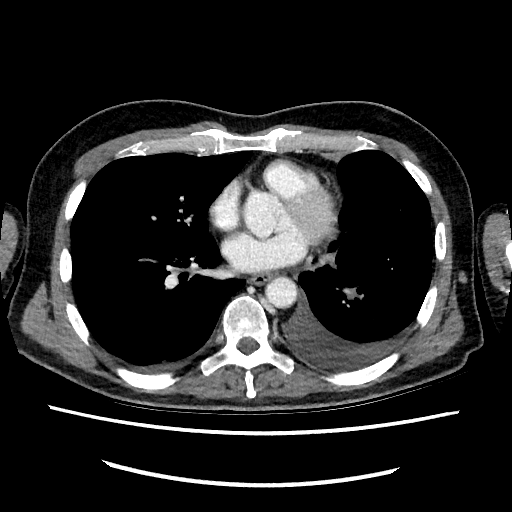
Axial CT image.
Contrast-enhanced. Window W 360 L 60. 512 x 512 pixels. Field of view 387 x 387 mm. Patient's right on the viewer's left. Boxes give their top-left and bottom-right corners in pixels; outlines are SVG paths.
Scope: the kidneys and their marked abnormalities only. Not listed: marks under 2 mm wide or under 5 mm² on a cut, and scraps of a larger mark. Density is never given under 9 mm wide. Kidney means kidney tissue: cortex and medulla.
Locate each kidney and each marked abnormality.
This slice is about 12 cm above the level of the kidney and shows no kidney.